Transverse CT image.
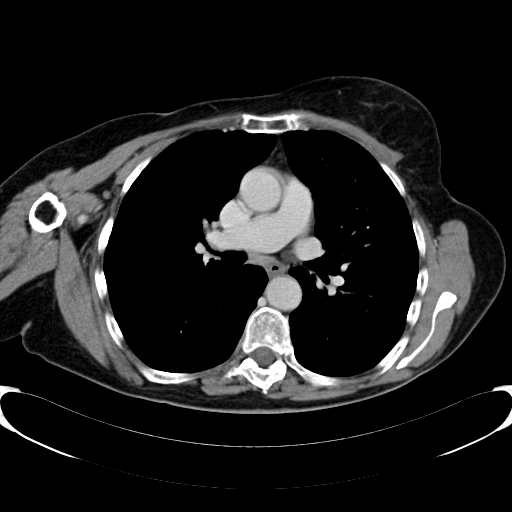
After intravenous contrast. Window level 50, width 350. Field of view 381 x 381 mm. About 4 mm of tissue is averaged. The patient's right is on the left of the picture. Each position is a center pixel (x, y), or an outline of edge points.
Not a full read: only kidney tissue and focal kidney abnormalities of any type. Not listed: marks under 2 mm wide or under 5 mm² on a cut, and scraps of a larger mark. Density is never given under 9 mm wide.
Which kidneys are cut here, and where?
This slice is roughly 10 cm above the level of the kidneys and shows no kidney.
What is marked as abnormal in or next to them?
None.